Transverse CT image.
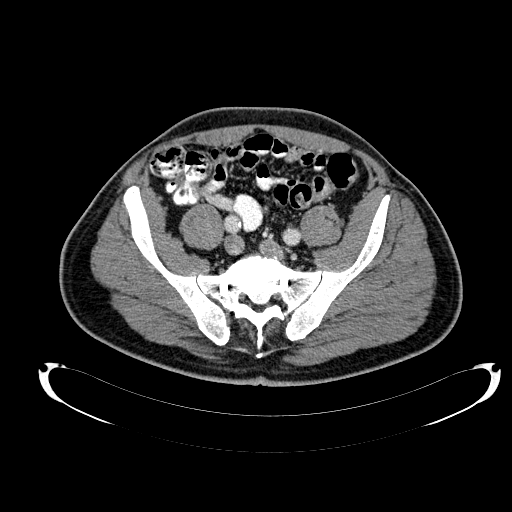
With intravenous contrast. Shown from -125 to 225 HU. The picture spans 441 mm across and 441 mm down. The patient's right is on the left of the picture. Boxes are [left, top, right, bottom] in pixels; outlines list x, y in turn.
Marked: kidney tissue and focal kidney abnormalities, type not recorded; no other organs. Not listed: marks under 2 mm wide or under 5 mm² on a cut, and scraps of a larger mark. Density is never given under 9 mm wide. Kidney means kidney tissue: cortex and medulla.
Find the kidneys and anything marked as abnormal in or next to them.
No kidney is on this slice, which lies about 9 cm below the level of the kidneys.